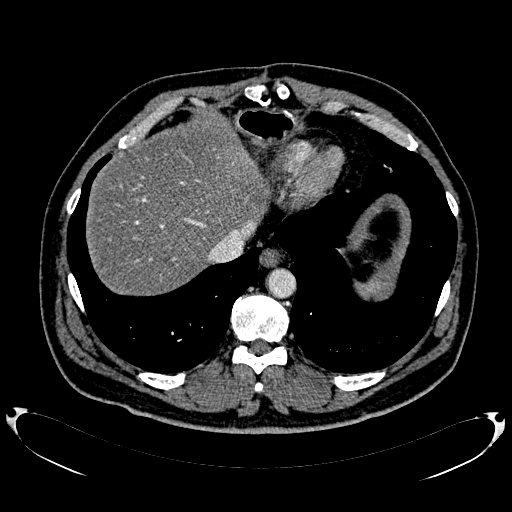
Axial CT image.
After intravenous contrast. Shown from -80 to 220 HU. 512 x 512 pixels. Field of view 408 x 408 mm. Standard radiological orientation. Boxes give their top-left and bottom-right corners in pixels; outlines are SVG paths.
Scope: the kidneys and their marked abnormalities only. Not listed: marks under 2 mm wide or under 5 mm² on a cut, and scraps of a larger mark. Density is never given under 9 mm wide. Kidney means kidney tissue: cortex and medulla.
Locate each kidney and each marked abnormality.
The slice lies above the level of the kidneys, by about 8 cm; no kidney tissue is cut.